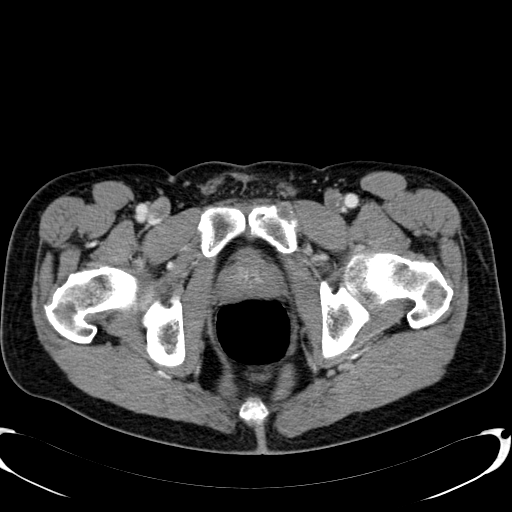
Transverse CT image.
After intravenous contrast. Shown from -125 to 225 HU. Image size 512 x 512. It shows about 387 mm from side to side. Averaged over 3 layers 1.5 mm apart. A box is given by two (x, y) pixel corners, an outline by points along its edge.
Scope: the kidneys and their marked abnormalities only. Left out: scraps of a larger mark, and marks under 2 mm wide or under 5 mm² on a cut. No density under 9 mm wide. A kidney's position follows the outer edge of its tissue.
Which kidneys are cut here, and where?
This slice is roughly 24 cm below the level of the kidney and shows no kidney.
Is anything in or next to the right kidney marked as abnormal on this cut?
No.
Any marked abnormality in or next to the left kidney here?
No.